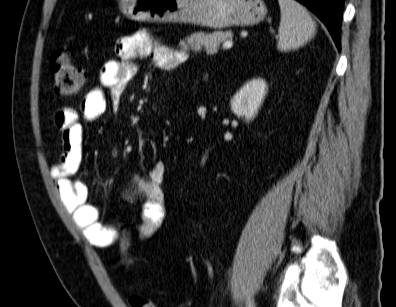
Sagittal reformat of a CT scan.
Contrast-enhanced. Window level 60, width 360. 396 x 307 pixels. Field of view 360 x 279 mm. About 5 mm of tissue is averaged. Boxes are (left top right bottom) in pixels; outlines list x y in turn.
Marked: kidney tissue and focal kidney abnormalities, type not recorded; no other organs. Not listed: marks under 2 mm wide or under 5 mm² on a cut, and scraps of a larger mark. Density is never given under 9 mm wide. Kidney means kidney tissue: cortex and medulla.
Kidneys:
Left kidney tissue: outline (253 79 265 80 268 90 261 102 262 105 259 107 259 110 253 116 253 118 250 119 241 118 232 112 231 110 232 101 244 84).
No focal lesion is recorded in the left kidney on this cut.